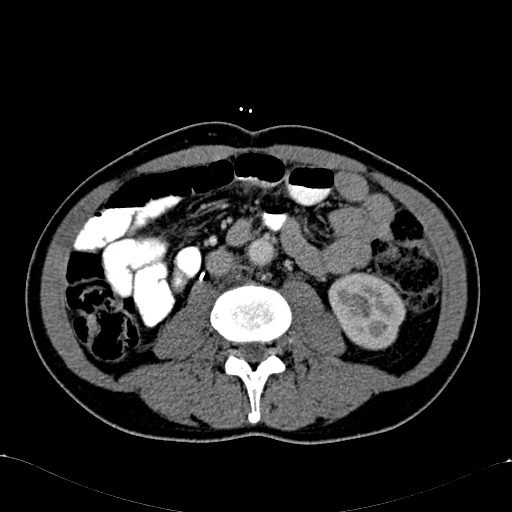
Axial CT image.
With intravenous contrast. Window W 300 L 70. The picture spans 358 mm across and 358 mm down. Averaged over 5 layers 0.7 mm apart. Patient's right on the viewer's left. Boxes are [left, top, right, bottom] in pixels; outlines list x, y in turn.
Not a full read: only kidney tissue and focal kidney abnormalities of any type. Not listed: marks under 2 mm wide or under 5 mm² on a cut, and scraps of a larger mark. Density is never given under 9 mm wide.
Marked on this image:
The right kidney is not seen on this cut. Left kidney tissue: outline [353, 273, 365, 273, 366, 275, 378, 276, 381, 279, 386, 280, 405, 302, 405, 320, 400, 326, 398, 338, 396, 339, 395, 343, 389, 348, 383, 350, 370, 350, 356, 345, 343, 332, 342, 326, 340, 325, 338, 318, 333, 313, 332, 307, 330, 306, 329, 302, 330, 286, 340, 277, 349, 276], cut through its lower pole.
The left kidney shows no marked focal lesion here.